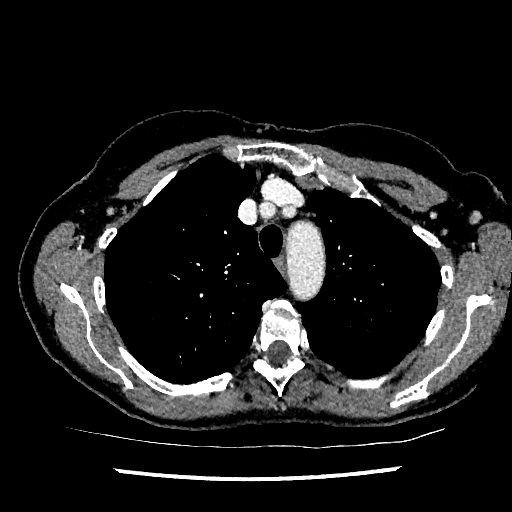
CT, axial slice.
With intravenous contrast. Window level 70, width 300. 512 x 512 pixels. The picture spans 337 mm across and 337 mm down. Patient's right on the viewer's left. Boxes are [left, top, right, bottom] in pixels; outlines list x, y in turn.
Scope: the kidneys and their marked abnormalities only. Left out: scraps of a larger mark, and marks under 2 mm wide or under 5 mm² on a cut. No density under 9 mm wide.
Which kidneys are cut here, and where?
The slice lies above the level of the kidneys, by roughly 21 cm; no kidney tissue is cut.
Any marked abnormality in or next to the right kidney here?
No.
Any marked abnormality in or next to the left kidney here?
No.